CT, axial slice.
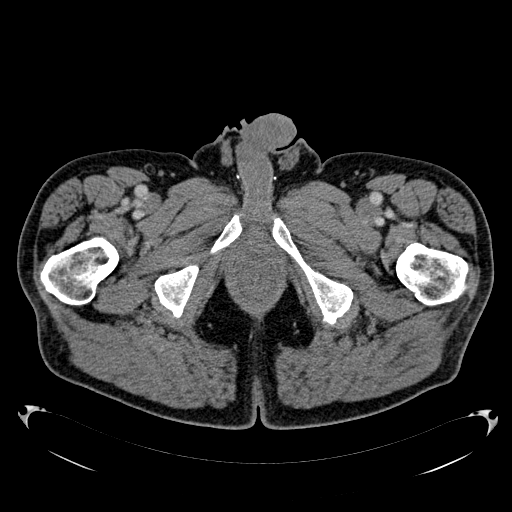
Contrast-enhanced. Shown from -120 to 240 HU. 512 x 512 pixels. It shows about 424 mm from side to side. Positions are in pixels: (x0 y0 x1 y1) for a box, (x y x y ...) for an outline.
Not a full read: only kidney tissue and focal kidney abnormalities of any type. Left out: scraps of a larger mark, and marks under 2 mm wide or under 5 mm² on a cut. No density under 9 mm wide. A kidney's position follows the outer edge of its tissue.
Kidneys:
The slice lies below the level of the kidney, by about 23 cm; no kidney tissue is cut.